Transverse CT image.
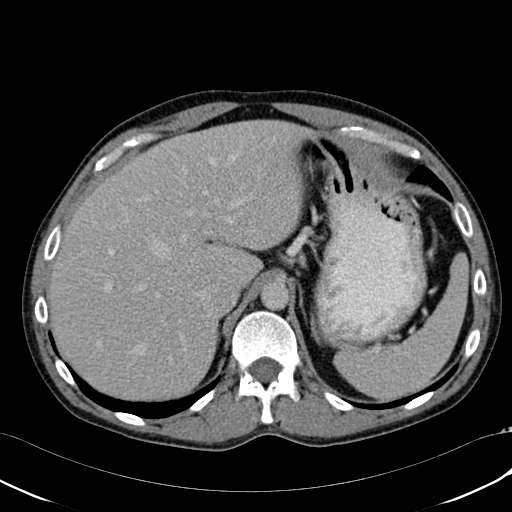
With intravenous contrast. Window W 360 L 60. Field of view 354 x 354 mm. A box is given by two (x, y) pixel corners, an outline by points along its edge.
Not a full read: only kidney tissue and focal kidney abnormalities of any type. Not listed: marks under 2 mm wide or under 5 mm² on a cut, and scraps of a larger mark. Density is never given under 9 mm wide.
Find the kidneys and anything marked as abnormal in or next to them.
This slice is less than 3 cm above the level of the kidneys and shows no kidney.